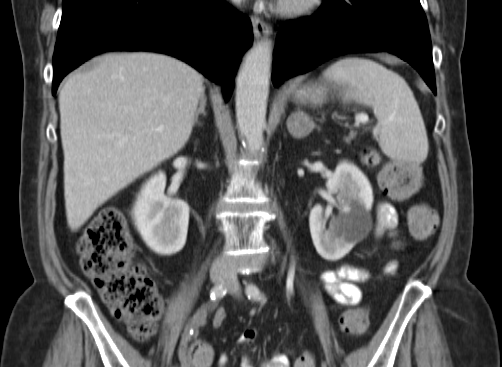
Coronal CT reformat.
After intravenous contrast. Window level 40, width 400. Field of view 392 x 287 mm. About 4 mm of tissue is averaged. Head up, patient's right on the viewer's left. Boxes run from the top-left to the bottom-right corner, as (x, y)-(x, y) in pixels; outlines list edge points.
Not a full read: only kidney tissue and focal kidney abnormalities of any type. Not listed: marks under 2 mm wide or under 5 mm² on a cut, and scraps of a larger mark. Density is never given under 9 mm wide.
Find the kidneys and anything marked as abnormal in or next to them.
Right kidney tissue: (131, 169)-(192, 258). Left kidney tissue: in two parts, outline (316, 206) (322, 207) (323, 216) (326, 218) (328, 224) (329, 223) (330, 218) (334, 218) (332, 222) (336, 225) (335, 231) (339, 235) (343, 236) (348, 243) (356, 243) (356, 246) (349, 253) (336, 262) (328, 261) (320, 257) (312, 240) (309, 227) (309, 216) (312, 209) and outline (342, 160) (346, 160) (356, 165) (369, 180) (373, 192) (373, 202) (370, 212) (367, 212) (364, 209) (363, 205) (359, 204) (357, 200) (352, 200) (350, 202) (350, 210) (348, 212) (344, 211) (337, 215) (339, 208) (338, 202) (333, 196) (335, 193) (327, 190) (327, 177) (335, 170) (336, 165).
The left kidney has a focal abnormality of 34 mm, lateral part, at (329, 199)-(373, 244); mean about 10 HU, near water density.
The right kidney shows no marked focal abnormality here.